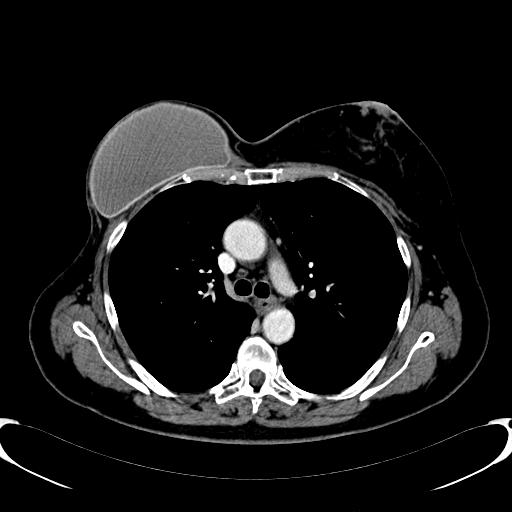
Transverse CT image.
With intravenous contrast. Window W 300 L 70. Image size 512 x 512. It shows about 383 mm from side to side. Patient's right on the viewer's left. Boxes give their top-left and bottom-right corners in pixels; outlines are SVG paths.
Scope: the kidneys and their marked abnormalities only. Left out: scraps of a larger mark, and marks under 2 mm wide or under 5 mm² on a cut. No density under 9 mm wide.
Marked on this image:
No kidney is on this slice, which lies roughly 17 cm above the level of the kidneys.